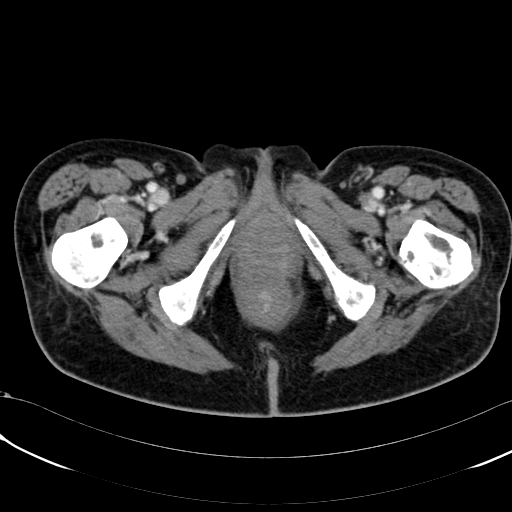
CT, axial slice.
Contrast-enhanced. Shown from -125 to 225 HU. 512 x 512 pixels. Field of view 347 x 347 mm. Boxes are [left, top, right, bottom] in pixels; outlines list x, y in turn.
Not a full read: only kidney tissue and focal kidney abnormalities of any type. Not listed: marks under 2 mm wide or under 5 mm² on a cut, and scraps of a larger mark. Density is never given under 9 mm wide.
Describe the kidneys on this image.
No kidney is on this slice, which lies roughly 19 cm below the level of the kidneys.